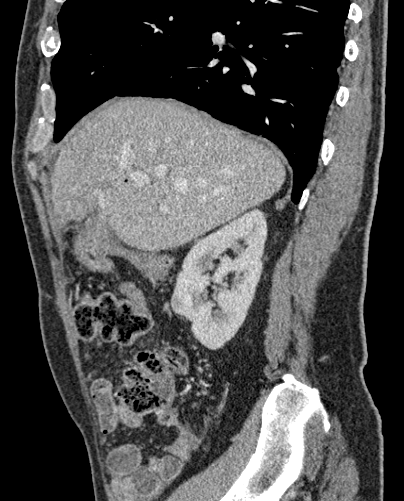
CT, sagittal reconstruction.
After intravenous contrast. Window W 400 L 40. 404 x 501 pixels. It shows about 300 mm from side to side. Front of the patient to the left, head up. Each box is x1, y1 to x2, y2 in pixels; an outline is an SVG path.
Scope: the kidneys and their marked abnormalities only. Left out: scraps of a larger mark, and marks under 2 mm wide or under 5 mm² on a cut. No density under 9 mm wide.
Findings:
Right kidney x1=170 y1=208 x2=269 y2=352.
9 x 7 mm abnormality of the right kidney, anterior lower pole, at x1=172 y1=298 x2=185 y2=311.